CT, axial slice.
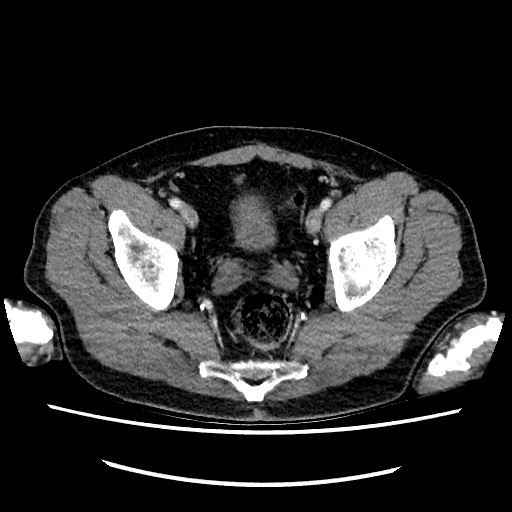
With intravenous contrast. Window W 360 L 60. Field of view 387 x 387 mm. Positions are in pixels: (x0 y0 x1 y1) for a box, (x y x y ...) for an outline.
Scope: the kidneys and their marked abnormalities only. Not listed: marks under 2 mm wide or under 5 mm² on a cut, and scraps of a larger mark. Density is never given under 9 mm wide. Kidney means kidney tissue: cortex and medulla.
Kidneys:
No kidney is on this slice, which lies about 15 cm below the level of the kidney.